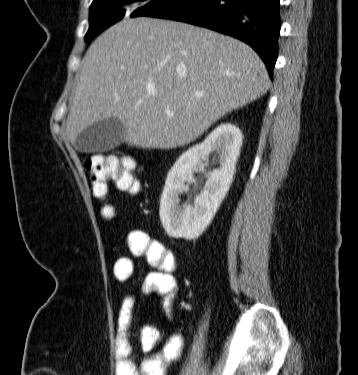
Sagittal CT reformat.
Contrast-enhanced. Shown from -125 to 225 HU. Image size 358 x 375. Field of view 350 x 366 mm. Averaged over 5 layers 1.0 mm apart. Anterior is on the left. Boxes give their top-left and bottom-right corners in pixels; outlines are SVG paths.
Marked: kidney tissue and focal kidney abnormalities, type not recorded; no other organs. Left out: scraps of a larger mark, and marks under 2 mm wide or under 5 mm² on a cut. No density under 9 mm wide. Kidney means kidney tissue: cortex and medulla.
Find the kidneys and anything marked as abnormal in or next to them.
Right kidney x1=158 y1=122 x2=244 y2=241.
No focal abnormality is marked in the right kidney on this image.